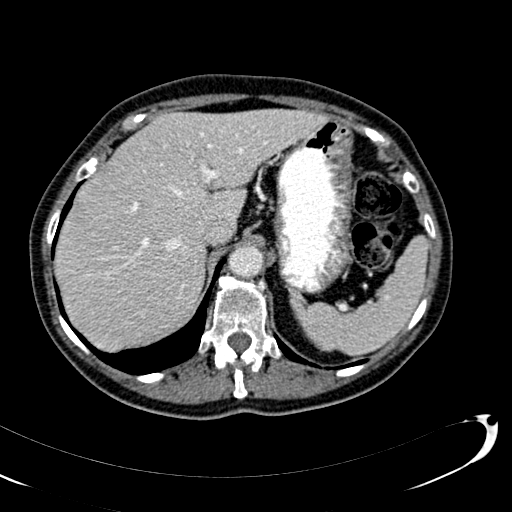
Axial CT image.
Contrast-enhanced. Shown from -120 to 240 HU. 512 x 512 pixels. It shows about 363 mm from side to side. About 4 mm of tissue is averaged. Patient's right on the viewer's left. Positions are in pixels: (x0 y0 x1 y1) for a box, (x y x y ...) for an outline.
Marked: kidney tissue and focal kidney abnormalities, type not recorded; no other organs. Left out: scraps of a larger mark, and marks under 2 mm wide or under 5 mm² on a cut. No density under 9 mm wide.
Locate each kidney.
No kidney is on this slice, which lies less than 3 cm above the level of the kidneys.
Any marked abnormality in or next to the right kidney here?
No.
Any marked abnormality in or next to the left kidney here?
No.